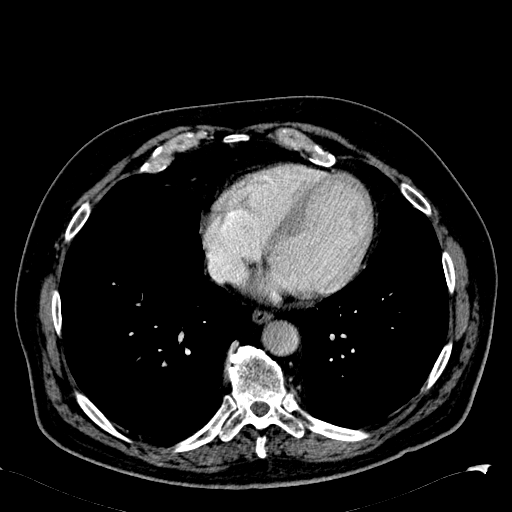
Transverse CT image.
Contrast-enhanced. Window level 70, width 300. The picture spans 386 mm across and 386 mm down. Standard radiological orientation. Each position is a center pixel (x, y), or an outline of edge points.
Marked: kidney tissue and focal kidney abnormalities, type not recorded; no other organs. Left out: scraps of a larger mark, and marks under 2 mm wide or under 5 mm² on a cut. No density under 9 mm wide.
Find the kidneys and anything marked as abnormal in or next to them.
This slice is about 11 cm above the level of the kidney and shows no kidney.